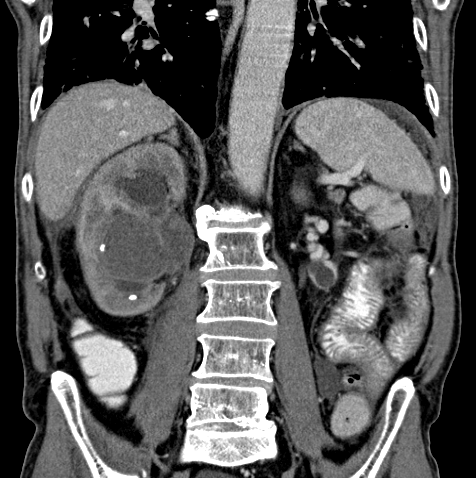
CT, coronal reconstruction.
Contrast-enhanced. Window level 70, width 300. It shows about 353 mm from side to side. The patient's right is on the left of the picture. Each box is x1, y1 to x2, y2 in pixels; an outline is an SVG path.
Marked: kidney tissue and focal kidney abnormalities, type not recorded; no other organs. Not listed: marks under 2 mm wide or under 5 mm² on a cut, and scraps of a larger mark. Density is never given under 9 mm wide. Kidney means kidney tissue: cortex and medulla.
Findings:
Right kidney tissue: in two parts, outline M147 142L163 144L175 152L183 164L188 181L186 184L187 195L182 198L173 197L167 188L166 181L155 173L145 171L133 174L123 180L119 186L122 195L127 201L132 204L133 209L107 210L93 221L86 230L83 239L93 249L94 254L100 264L98 270L100 272L107 274L131 278L128 281H121L117 286L118 288L124 293L125 298L127 300L132 299L134 295H139V292L145 285V284L142 280H147L161 274L156 281L165 284L163 297L154 309L140 315L116 316L107 313L99 306L89 288V285L86 282L84 271L81 264L82 257L77 246V232L75 227L77 207L82 195L84 184L94 175L103 164L126 150Z and x1=164 y1=200 x2=186 y2=215. Left kidney tissue: in two parts, outline M296 183H305L308 185L310 191V199L309 200L302 202L294 196V185Z and x1=319 y1=257 x2=339 y2=283.
83 x 52 mm focal lesion of the right kidney, medial part, outline M108 209H146L153 211L174 210L183 213L190 225L195 240L185 250L188 258L182 266V268L179 270H170L155 276L149 280H135L127 277H120L98 272L100 266L95 258L92 248L84 242L83 237L90 223Z; average density 35 HU, darker than the nearby kidney tissue (about 60 HU), partly over 300 HU. The left kidney has a focal lesion of 24 x 14 mm, lower pole, at x1=307 y1=259 x2=335 y2=289; mean about 5 HU, near water density.